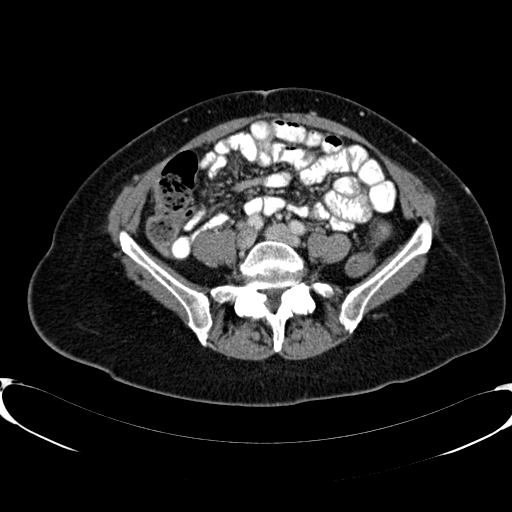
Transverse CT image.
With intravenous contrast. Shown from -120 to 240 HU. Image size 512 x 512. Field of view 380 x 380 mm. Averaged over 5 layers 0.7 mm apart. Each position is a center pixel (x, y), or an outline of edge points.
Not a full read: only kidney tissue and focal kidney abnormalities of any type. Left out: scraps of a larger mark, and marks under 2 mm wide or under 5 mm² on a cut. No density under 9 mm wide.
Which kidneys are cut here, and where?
The slice lies below the level of the kidneys, by about 5 cm; no kidney tissue is cut.
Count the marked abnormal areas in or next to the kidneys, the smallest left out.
None.